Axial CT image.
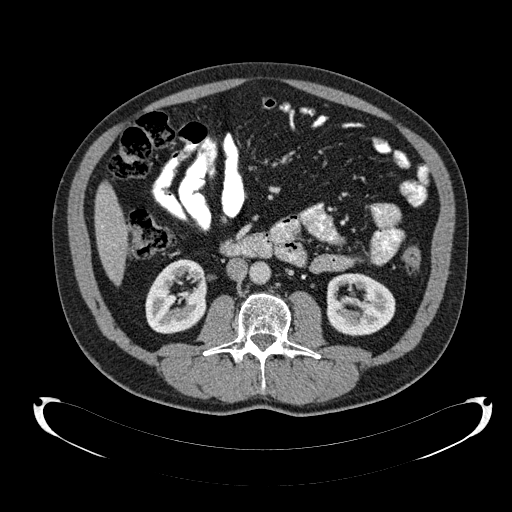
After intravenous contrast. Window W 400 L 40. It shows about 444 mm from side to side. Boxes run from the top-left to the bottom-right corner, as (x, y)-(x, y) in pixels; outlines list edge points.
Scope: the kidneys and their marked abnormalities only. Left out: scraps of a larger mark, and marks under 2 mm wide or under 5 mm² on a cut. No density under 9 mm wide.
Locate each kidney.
The right renal parenchyma is at (143, 257)-(209, 335). Left kidney (325, 272)-(397, 338).
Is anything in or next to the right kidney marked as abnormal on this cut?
No. No focal abnormality is marked in the right kidney on this image.
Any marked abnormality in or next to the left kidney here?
No. The left kidney shows no marked lesion here.